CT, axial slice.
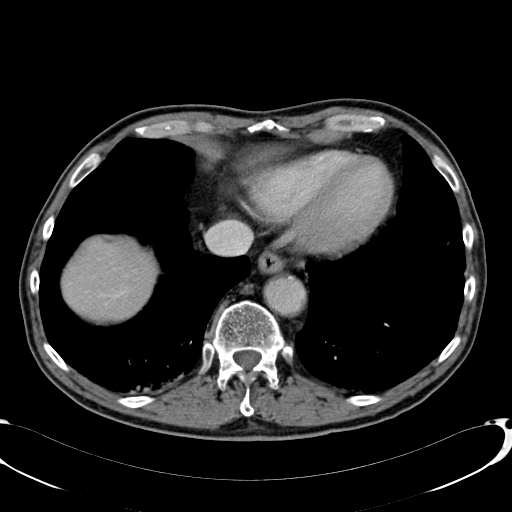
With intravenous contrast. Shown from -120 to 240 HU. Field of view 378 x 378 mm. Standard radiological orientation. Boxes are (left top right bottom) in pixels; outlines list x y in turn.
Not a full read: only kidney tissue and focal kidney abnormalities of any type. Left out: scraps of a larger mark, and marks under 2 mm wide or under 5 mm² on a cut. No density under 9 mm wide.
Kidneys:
No kidney is on this slice, which lies roughly 6 cm above the level of the kidneys.